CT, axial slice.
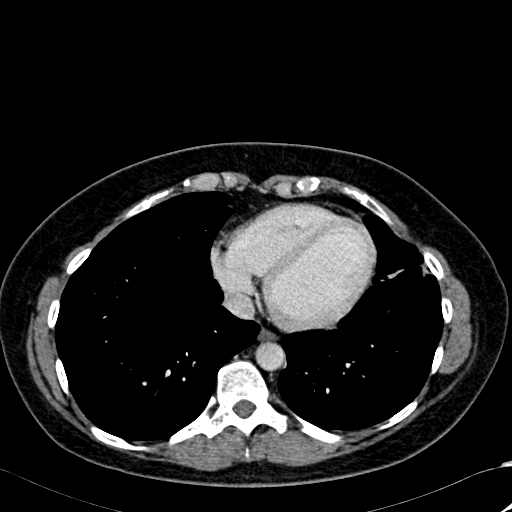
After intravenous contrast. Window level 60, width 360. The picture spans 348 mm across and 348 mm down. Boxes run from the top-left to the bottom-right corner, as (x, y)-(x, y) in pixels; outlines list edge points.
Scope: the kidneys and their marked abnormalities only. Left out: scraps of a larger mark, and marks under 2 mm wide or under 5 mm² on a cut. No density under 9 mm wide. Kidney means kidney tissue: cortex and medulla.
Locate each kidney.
No kidney is on this slice, which lies about 6 cm above the level of the kidneys.
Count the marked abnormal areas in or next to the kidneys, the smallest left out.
None.